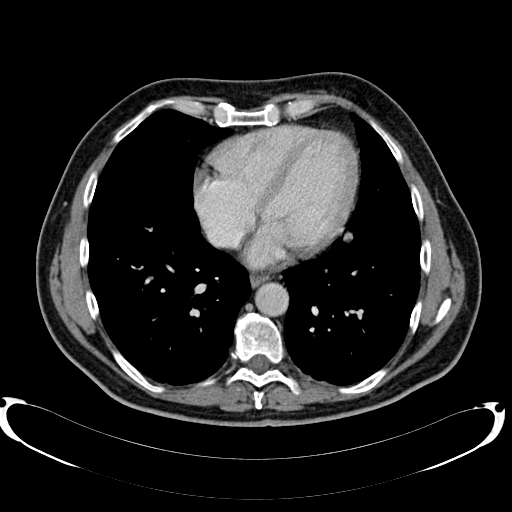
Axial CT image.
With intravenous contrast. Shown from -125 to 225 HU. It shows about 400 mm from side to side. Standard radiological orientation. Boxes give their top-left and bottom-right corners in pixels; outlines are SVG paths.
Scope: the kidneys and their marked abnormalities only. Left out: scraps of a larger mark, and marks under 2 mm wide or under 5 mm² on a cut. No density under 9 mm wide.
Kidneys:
No kidney is on this slice, which lies about 7 cm above the level of the kidneys.